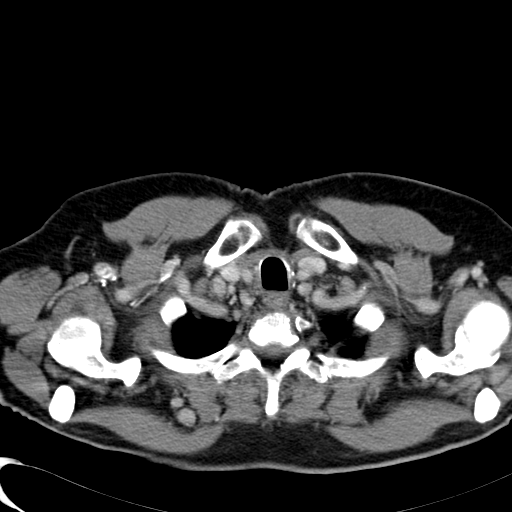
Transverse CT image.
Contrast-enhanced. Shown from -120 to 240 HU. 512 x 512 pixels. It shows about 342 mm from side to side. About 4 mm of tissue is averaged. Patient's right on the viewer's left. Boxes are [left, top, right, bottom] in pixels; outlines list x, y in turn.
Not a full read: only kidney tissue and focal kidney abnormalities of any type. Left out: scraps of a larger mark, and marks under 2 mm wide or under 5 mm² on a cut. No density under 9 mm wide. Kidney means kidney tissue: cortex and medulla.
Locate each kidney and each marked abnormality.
This slice is about 27 cm above the level of the kidneys and shows no kidney.